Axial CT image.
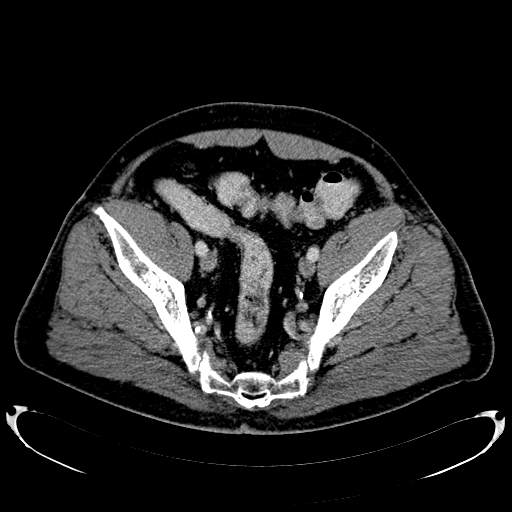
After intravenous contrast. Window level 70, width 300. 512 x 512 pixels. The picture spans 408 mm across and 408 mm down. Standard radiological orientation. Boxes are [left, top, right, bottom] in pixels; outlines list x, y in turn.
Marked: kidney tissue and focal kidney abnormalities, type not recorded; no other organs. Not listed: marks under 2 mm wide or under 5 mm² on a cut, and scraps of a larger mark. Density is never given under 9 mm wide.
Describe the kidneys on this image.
This slice is about 9 cm below the level of the kidneys and shows no kidney.